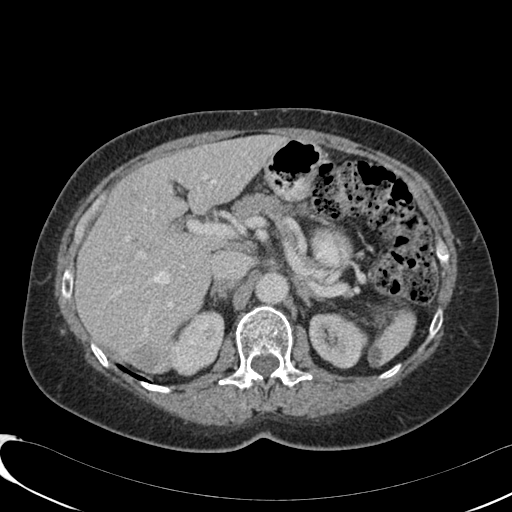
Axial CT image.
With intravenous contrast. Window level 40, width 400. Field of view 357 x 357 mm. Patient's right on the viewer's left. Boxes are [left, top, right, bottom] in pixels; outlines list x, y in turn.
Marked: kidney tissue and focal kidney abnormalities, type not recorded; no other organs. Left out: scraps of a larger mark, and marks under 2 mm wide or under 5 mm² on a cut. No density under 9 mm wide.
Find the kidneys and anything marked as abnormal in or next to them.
Right kidney tissue: [170, 309, 226, 378]; the slice crosses its upper pole. Left kidney [307, 312, 369, 370]; the slice crosses its upper pole.
No focal lesion is recorded in either kidney on this cut.